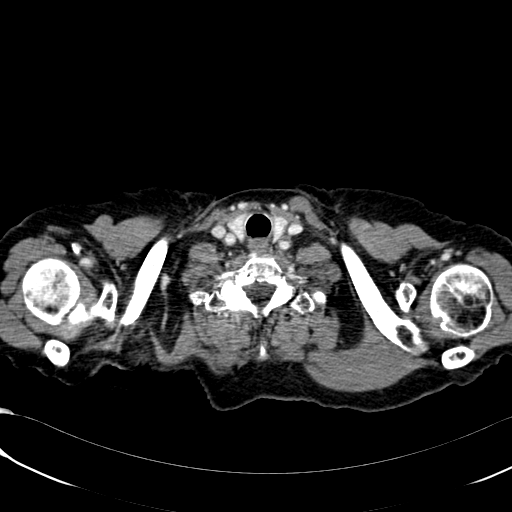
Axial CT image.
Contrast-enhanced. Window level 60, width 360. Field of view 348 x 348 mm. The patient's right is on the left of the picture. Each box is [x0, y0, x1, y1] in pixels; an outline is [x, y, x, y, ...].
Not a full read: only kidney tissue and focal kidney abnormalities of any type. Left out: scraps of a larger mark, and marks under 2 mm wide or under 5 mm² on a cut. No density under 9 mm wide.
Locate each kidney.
No kidney is on this slice, which lies roughly 27 cm above the level of the kidneys.
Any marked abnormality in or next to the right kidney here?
No.
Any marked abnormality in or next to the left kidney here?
No.